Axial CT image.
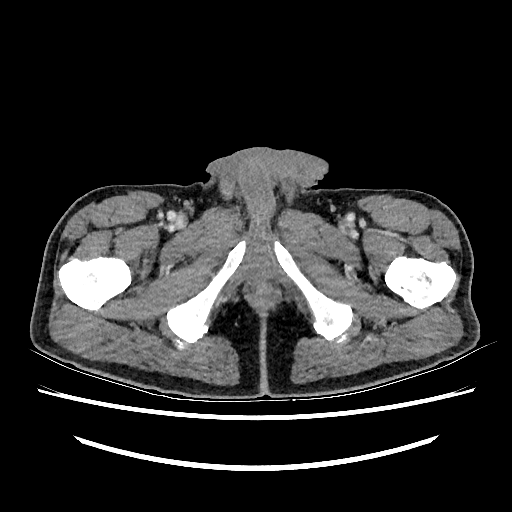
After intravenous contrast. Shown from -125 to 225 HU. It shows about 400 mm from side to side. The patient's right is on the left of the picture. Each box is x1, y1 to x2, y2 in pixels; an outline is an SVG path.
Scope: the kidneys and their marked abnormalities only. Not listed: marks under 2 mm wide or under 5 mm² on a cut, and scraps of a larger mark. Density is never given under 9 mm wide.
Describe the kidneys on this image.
This slice is roughly 22 cm below the level of the kidneys and shows no kidney.